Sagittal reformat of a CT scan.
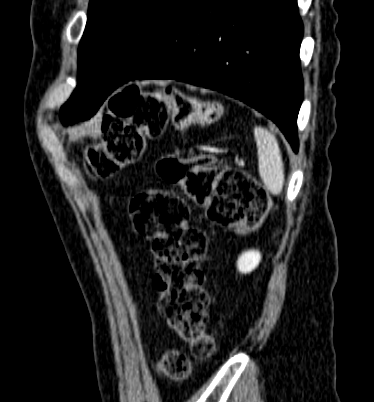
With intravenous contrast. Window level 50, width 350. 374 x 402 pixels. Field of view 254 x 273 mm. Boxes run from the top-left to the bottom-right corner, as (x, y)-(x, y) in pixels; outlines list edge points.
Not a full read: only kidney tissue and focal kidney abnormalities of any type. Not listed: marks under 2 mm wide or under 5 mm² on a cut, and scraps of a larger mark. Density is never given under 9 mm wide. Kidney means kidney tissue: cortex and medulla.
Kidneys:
The left renal parenchyma is at (236, 247)-(262, 276).
No lesion is recorded in the left kidney on this cut.